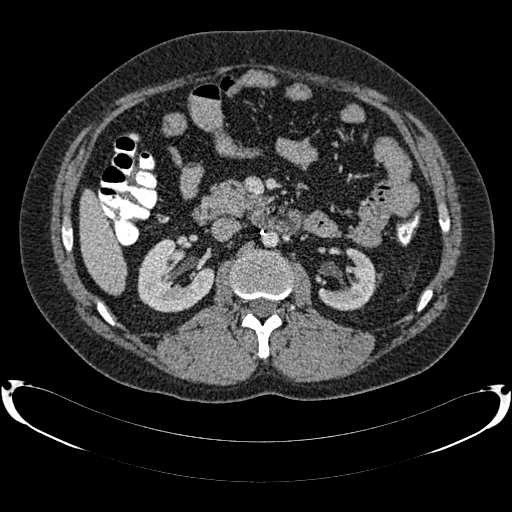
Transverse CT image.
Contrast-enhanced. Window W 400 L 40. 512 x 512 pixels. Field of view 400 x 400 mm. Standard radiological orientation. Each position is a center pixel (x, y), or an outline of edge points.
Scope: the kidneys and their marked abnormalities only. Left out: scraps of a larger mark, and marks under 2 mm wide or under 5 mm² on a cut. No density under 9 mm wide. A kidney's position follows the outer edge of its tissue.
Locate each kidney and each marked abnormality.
Right kidney tissue: outline (164, 239) (172, 239) (174, 242) (174, 250) (172, 255) (166, 262) (166, 274) (163, 277) (163, 279) (167, 283) (169, 283) (171, 287) (187, 287) (196, 277) (196, 275) (200, 271) (205, 269) (212, 270) (212, 272) (214, 273) (214, 280) (212, 281) (209, 292) (204, 297) (202, 297) (195, 305) (188, 308) (184, 308) (183, 310) (179, 311) (156, 310) (155, 308) (147, 305) (142, 300) (140, 292) (138, 291) (138, 282) (140, 281) (140, 269) (143, 260) (145, 259) (147, 253) (157, 243) (163, 241), cut through its middle third. Left kidney tissue: outline (348, 249) (357, 249) (367, 257) (376, 272) (377, 284) (370, 300) (365, 305) (356, 309) (341, 311) (326, 305) (320, 297) (318, 290) (320, 288) (326, 288) (332, 291) (340, 291) (347, 288) (354, 281) (357, 274) (354, 268) (355, 265) (353, 261) (346, 255) (346, 251), cut through its middle third.
No focal abnormality is marked in either kidney on this image.